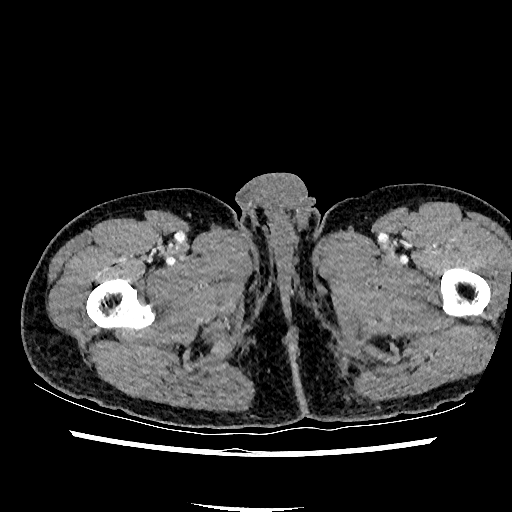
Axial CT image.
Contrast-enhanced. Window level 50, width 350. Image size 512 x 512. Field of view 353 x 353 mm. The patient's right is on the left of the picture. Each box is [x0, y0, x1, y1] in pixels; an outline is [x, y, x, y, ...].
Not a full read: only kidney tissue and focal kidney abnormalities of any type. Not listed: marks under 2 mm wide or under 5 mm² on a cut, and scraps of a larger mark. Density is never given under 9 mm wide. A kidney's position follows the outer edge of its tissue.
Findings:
The slice lies below the level of the kidneys, by about 25 cm; no kidney tissue is cut.